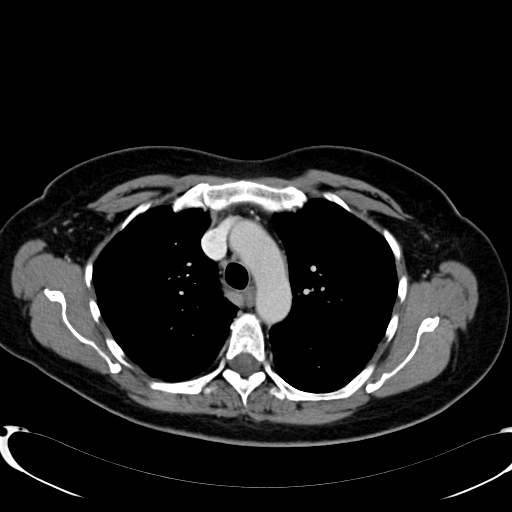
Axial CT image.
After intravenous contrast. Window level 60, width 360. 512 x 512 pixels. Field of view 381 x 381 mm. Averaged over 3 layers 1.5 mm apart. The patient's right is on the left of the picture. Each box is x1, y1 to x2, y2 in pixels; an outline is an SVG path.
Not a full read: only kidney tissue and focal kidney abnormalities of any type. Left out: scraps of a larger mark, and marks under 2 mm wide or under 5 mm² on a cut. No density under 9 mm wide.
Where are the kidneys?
No kidney is on this slice, which lies about 18 cm above the level of the kidneys.
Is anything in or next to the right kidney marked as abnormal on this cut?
No.
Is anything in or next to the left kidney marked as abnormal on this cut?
No.